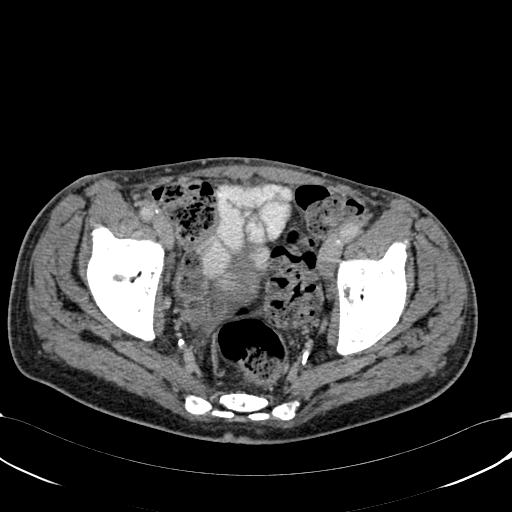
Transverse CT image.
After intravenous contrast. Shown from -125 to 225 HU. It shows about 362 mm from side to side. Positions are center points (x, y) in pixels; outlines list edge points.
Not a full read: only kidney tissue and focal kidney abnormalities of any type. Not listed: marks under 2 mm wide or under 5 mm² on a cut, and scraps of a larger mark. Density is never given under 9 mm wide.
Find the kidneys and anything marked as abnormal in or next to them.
This slice is about 13 cm below the level of the kidneys and shows no kidney.